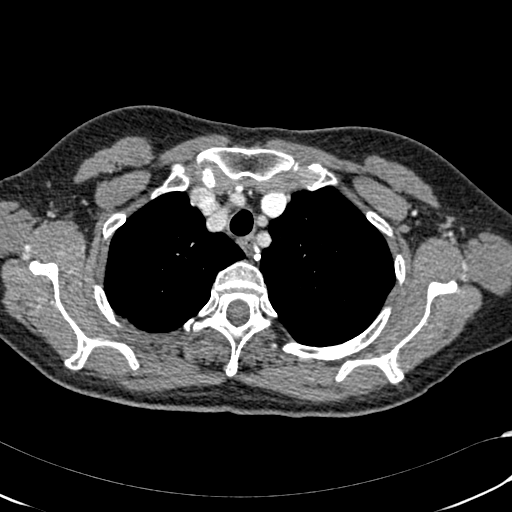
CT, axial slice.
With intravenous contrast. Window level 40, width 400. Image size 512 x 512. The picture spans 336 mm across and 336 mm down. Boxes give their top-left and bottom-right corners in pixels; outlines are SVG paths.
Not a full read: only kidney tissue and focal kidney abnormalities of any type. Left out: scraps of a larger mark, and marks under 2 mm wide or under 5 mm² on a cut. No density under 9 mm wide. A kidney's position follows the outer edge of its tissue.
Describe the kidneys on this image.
No kidney is on this slice, which lies about 23 cm above the level of the kidneys.